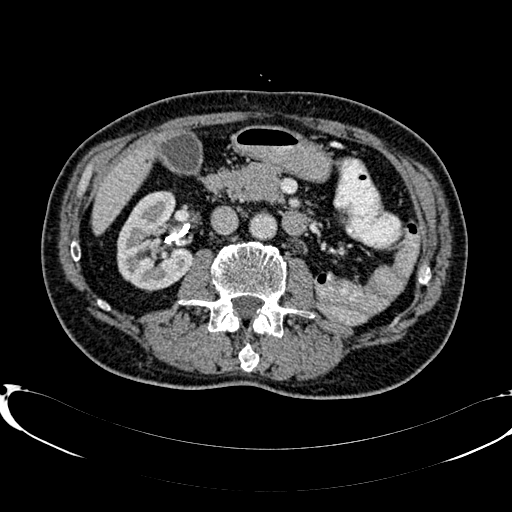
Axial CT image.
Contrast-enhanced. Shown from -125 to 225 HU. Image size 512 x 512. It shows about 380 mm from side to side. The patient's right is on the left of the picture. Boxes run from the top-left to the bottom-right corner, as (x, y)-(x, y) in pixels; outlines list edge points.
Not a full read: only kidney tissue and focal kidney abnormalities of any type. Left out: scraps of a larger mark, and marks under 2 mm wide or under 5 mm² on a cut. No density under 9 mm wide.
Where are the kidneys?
Right kidney tissue: (115, 191)-(195, 292). The left renal fossa holds no kidney.
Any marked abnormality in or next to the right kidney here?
Yes. Focal lesion of the right kidney, at (138, 250)-(146, 259); seen only at its margin on this cut.
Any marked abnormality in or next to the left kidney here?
No.